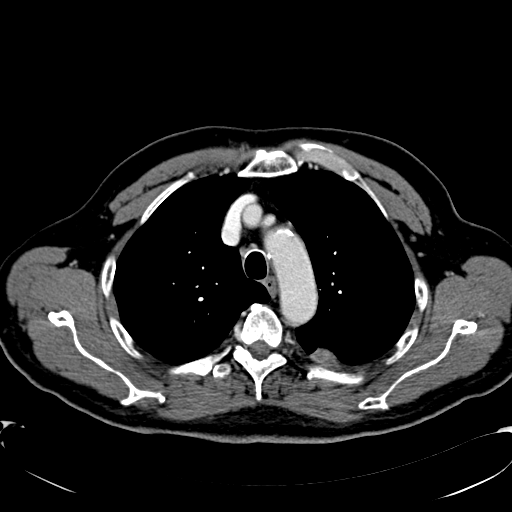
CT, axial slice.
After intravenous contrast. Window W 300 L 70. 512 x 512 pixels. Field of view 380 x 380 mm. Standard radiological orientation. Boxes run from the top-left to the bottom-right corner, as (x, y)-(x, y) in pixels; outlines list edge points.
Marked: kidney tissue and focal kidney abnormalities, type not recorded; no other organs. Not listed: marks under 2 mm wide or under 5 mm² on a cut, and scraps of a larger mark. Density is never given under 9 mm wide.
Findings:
The slice lies above the level of the kidney, by about 20 cm; no kidney tissue is cut.